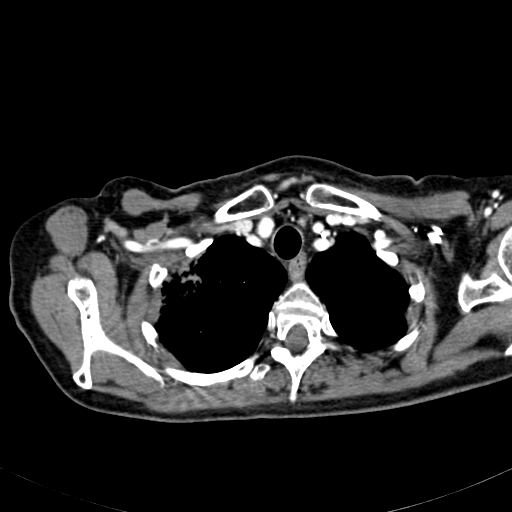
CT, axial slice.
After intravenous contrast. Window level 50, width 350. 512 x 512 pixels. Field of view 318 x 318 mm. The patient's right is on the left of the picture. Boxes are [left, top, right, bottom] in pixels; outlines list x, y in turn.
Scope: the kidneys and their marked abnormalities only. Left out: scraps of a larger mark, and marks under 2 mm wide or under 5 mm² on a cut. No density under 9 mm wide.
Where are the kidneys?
No kidney is on this slice, which lies about 22 cm above the level of the kidneys.
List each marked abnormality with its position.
None.